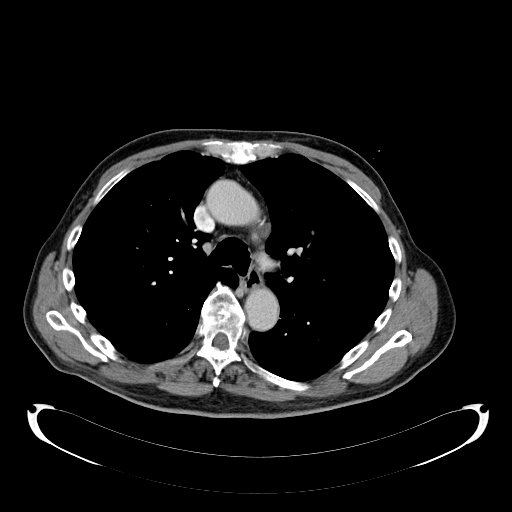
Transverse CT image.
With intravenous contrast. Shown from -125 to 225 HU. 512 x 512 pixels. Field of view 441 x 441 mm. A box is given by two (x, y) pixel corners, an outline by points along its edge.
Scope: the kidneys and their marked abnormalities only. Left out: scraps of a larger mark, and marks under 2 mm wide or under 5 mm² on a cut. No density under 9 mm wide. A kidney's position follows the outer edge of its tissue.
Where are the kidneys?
This slice is roughly 16 cm above the level of the kidneys and shows no kidney.
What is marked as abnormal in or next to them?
None.